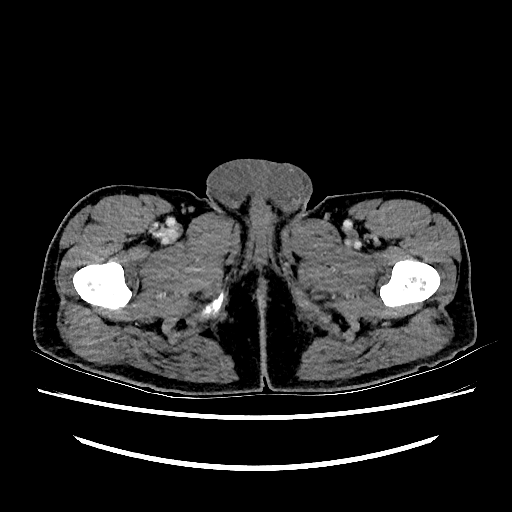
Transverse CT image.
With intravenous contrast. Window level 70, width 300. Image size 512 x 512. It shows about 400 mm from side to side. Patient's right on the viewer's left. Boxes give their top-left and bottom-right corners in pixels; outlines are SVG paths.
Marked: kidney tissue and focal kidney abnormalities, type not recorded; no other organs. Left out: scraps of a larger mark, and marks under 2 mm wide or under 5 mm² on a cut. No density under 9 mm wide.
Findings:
No kidney is on this slice, which lies roughly 24 cm below the level of the kidneys.